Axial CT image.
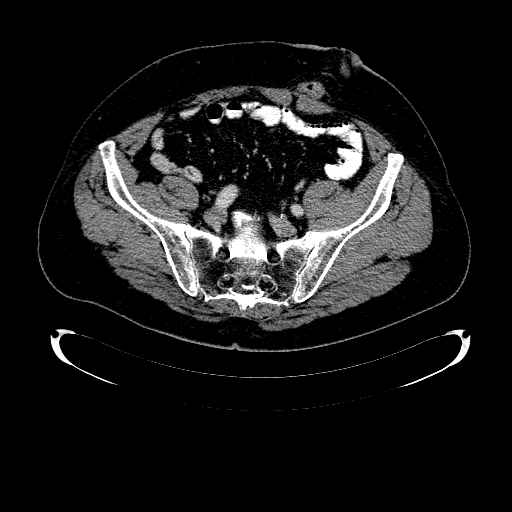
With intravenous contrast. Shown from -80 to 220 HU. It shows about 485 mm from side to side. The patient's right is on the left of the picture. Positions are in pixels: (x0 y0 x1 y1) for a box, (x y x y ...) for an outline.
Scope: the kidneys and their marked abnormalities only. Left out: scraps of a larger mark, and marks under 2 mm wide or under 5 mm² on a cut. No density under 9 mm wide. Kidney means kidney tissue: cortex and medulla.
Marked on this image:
No kidney is on this slice, which lies about 8 cm below the level of the kidneys.